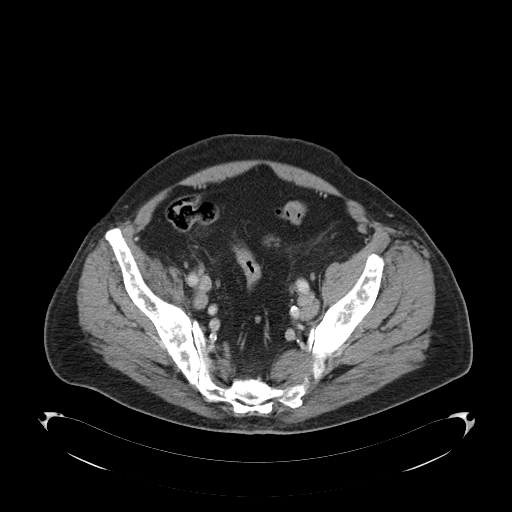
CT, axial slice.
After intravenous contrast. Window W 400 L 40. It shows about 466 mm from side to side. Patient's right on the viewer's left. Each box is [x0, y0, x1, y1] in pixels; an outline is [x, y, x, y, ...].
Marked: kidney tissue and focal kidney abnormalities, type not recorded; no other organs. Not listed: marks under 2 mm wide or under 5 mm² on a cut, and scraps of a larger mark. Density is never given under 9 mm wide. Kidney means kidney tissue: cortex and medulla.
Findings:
The slice lies below the level of the kidneys, by roughly 14 cm; no kidney tissue is cut.